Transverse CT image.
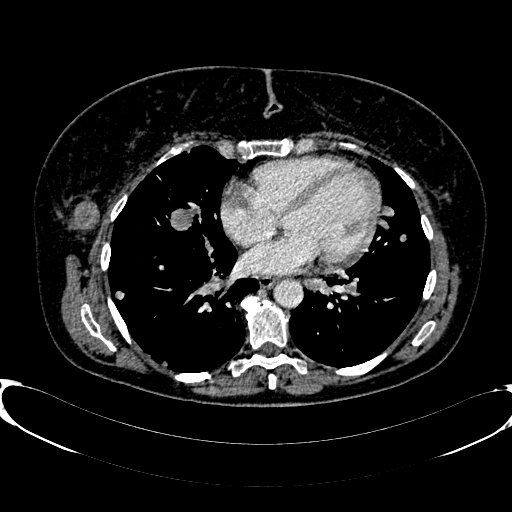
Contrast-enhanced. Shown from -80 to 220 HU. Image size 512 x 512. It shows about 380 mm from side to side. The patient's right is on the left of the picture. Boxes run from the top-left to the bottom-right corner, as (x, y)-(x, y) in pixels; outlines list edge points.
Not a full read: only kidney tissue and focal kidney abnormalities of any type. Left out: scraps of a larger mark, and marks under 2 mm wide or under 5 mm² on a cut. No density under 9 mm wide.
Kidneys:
No kidney is on this slice, which lies roughly 7 cm above the level of the kidneys.